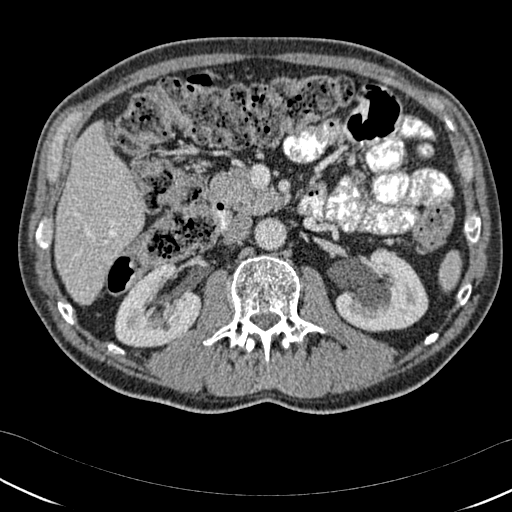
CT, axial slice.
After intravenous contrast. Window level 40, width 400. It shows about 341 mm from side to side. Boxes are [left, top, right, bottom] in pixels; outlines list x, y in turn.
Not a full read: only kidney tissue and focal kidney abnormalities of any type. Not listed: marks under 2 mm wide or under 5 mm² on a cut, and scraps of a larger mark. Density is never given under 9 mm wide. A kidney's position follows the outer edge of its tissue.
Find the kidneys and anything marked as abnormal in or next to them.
Right kidney tissue: outline [162, 264, 171, 264, 172, 266, 174, 266, 174, 268, 176, 269, 176, 275, 173, 278, 169, 279, 168, 281, 166, 281, 159, 288, 156, 296, 150, 302, 147, 303, 147, 310, 153, 312, 153, 317, 163, 317, 170, 310, 171, 306, 183, 294, 192, 293, 200, 297, 200, 312, 198, 313, 197, 318, 195, 319, 192, 326, 189, 328, 188, 332, 178, 336, 177, 338, 172, 339, 167, 344, 154, 345, 153, 347, 142, 348, 134, 347, 133, 345, 123, 344, 121, 341, 117, 339, 115, 331, 116, 316, 120, 308, 120, 305, 128, 295, 129, 291, 141, 279, 145, 278, 147, 275, 154, 272]; the slice crosses its interpolar region. Left kidney tissue: outline [374, 252, 390, 253, 405, 261, 414, 270, 421, 282, 423, 289, 425, 289, 425, 293, 427, 293, 427, 298, 429, 299, 427, 310, 414, 323, 409, 326, 398, 329, 364, 329, 351, 324, 343, 318, 336, 309, 336, 295, 340, 292, 348, 291, 361, 285, 376, 284, 388, 279, 387, 278, 374, 272, 370, 268, 370, 258], cut through its interpolar region.
No focal abnormality is marked in the right kidney on this image.